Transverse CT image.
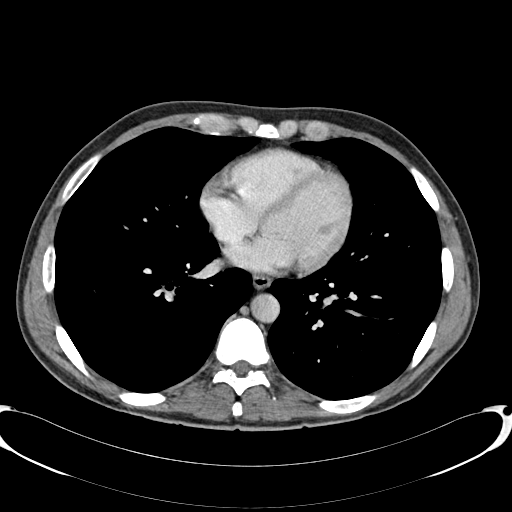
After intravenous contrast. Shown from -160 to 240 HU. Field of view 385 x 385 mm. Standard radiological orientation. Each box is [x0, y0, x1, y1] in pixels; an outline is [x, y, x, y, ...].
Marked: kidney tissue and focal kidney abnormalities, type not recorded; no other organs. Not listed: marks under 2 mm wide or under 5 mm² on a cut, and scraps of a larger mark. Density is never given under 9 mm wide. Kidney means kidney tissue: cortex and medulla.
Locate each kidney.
This slice is about 11 cm above the level of the kidneys and shows no kidney.
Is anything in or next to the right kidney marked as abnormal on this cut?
No.
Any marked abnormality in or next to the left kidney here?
No.